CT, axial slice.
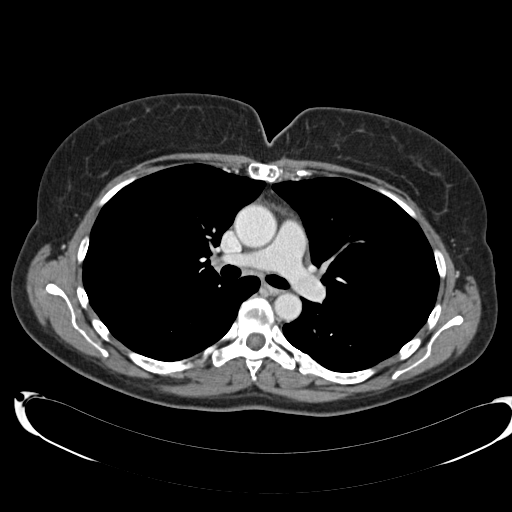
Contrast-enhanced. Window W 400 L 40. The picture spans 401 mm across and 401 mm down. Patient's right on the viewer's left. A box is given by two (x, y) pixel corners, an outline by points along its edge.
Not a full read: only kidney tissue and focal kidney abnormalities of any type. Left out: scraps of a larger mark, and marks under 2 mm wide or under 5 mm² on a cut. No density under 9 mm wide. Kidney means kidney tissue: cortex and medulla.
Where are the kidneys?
The slice lies above the level of the kidneys, by roughly 17 cm; no kidney tissue is cut.
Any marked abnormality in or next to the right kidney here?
No.
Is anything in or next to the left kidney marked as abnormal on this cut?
No.